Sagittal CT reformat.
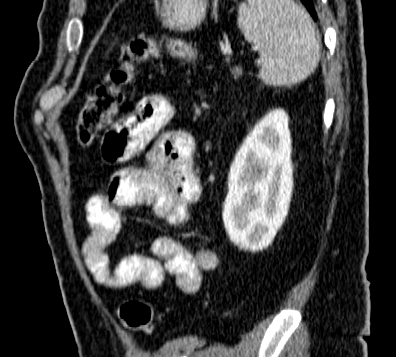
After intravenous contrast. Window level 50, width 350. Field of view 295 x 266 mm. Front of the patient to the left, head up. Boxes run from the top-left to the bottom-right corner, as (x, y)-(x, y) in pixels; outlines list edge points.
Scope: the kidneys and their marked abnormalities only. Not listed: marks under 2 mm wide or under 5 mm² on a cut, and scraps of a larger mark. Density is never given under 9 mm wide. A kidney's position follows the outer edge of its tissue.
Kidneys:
Left kidney tissue: outline (272, 111) (283, 111) (286, 113) (288, 119) (288, 127) (290, 130) (291, 137) (291, 162) (293, 164) (293, 191) (291, 193) (291, 200) (288, 205) (286, 219) (276, 233) (275, 238) (271, 244) (262, 252) (245, 252) (238, 248) (232, 242) (228, 236) (227, 229) (224, 224) (223, 210) (225, 198) (228, 193) (228, 175) (231, 170) (232, 163) (235, 160) (236, 154) (239, 152) (239, 149) (244, 141) (258, 124) (259, 121).
No abnormality is recorded in the left kidney on this cut.